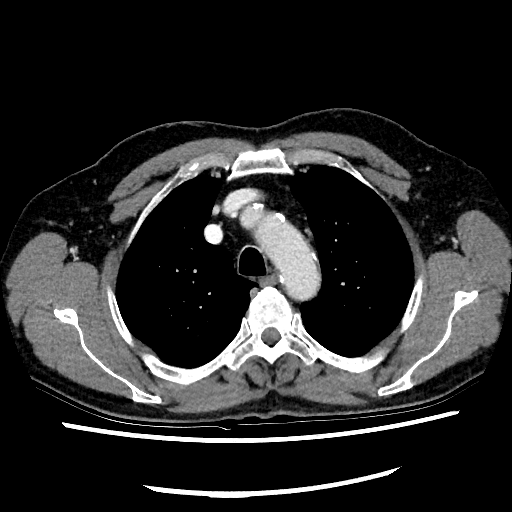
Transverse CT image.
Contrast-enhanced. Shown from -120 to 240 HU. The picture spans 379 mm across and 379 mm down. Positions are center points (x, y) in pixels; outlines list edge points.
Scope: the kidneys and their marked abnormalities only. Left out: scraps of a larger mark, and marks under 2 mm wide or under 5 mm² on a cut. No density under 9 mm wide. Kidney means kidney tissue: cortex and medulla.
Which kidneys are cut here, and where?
This slice is about 22 cm above the level of the kidneys and shows no kidney.
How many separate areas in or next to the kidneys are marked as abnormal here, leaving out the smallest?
None.